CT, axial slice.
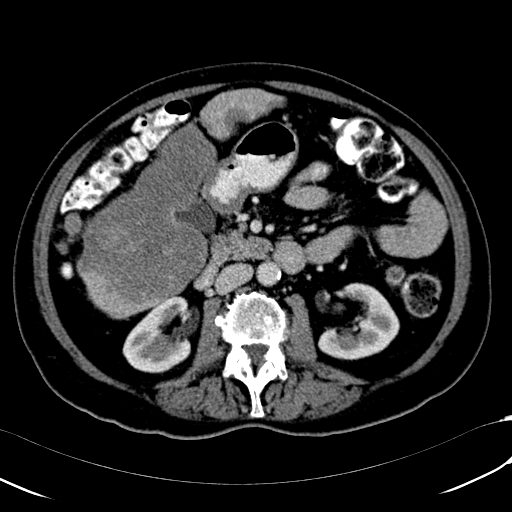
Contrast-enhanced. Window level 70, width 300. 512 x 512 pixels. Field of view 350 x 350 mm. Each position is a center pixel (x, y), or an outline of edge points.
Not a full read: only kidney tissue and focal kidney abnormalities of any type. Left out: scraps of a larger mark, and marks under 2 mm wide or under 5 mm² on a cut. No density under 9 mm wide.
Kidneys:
Right kidney tissue: outline (175, 297) (182, 298) (185, 301) (187, 305) (185, 312) (171, 323) (160, 326) (159, 329) (170, 340) (188, 340) (190, 354) (182, 361) (174, 364) (169, 369) (162, 372) (140, 370) (136, 367) (131, 366) (127, 362) (125, 355) (123, 354) (124, 342) (129, 332) (153, 309) (171, 298), cut through its middle third. Left kidney tissue: outline (354, 283) (368, 285) (378, 290) (383, 295) (387, 303) (391, 306) (393, 312) (397, 316) (399, 321) (399, 329) (386, 347) (375, 353) (359, 359) (337, 358) (331, 354) (322, 351) (319, 347) (318, 348) (319, 340) (321, 339) (322, 335) (327, 330) (332, 330) (337, 333) (341, 331) (350, 332) (353, 337) (355, 337) (359, 334) (361, 327) (364, 324) (364, 320) (369, 315) (369, 310) (365, 306) (362, 306) (348, 294) (346, 294) (343, 288); the slice crosses its middle third.
No focal abnormality is recorded in either kidney on this cut.